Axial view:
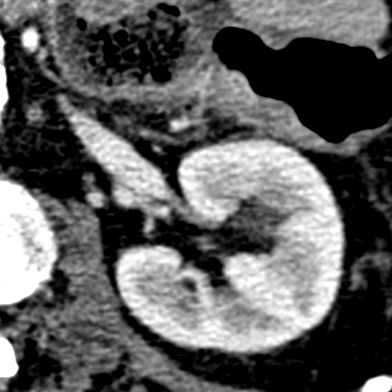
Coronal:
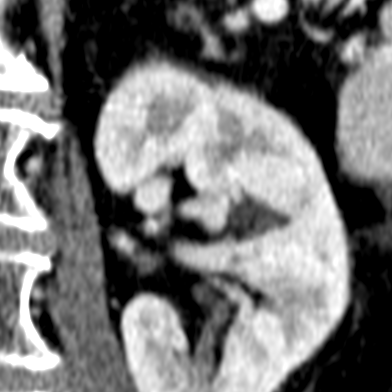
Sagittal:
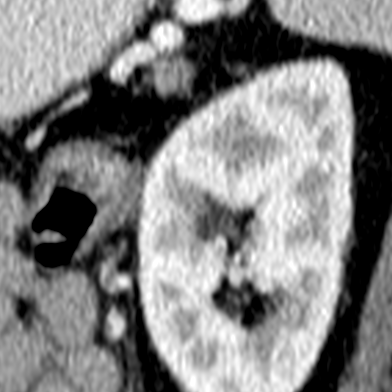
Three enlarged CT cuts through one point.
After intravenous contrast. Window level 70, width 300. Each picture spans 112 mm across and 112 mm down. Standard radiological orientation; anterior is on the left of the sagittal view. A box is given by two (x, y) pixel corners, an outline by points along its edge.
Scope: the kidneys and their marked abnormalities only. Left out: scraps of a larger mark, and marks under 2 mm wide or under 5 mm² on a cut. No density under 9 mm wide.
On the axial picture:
Left kidney tissue: outline (237, 141) (280, 141) (288, 144) (296, 152) (302, 152) (306, 159) (319, 169) (322, 178) (327, 180) (336, 208) (341, 211) (341, 218) (344, 222) (344, 262) (341, 265) (341, 287) (336, 289) (336, 300) (333, 303) (333, 309) (322, 317) (321, 323) (307, 329) (302, 337) (297, 337) (291, 340) (288, 345) (274, 351) (223, 351) (219, 348) (179, 346) (173, 340) (162, 337) (154, 329) (137, 320) (131, 309) (126, 306) (123, 301) (123, 295) (120, 292) (117, 264) (124, 249) (129, 249) (132, 246) (163, 246) (167, 249) (172, 249) (173, 253) (180, 260) (183, 260) (188, 268) (208, 274) (209, 281) (212, 284) (221, 287) (225, 283) (225, 261) (232, 254) (265, 254) (267, 249) (275, 244) (271, 238) (277, 234) (278, 227) (291, 214) (287, 210) (273, 207) (268, 202) (251, 194) (247, 196) (244, 201) (238, 202) (227, 218) (221, 221) (209, 221) (195, 212) (183, 184) (178, 181) (178, 164) (182, 163) (190, 152) (209, 149) (212, 144) (233, 144); the slice crosses its interpolar region.
- The left kidney has a focal lesion of 16 x 14 mm, anterior part, outline (252, 194) (266, 202) (269, 202) (274, 207) (279, 207) (282, 210) (288, 210) (291, 215) (278, 228) (278, 232) (275, 237) (268, 238) (266, 240) (249, 238) (234, 224) (234, 219) (242, 212) (245, 197); about 15 HU inside, hypodense to the adjacent parenchyma (135 HU).
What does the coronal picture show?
Left kidney tissue: outline (150, 62) (164, 62) (172, 66) (185, 68) (213, 83) (221, 83) (242, 89) (257, 98) (265, 100) (272, 108) (280, 111) (290, 119) (303, 133) (305, 139) (317, 153) (322, 170) (329, 182) (333, 201) (344, 226) (349, 253) (347, 305) (342, 319) (337, 323) (329, 339) (289, 376) (277, 391) (141, 391) (135, 381) (123, 342) (123, 313) (130, 302) (144, 294) (155, 295) (171, 302) (183, 323) (186, 351) (189, 359) (213, 368) (218, 366) (225, 358) (227, 332) (239, 312) (245, 307) (260, 307) (263, 302) (258, 294) (245, 286) (243, 274) (246, 259) (273, 226) (285, 225) (289, 222) (287, 216) (269, 208) (251, 194) (245, 194) (238, 201) (223, 192) (204, 191) (190, 183) (185, 172) (176, 165) (165, 168) (158, 177) (150, 182) (141, 184) (132, 192) (118, 193) (112, 191) (96, 156) (97, 127) (109, 95) (122, 78) (134, 68) (cut off by the picture's edge).
16 x 12 mm focal lesion of the left kidney, interpolar region, outline (245, 194) (252, 194) (256, 198) (262, 200) (270, 208) (288, 216) (289, 223) (286, 225) (274, 226) (266, 235) (251, 236) (246, 234) (236, 225) (235, 217) (232, 213) (234, 205) (239, 203).
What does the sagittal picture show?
Left kidney tissue: (134, 53)-(358, 391).
- Focal lesion of the left kidney, anterior interpolar region, 15 x 10 mm, at (196, 191)-(242, 238).
Axial (232, 192)-(293, 242), coronal (230, 192)-(291, 238) and sagittal (196, 191)-(242, 238) show the same focal lesion: left kidney, anterior interpolar region, 16 mm wide, 13 mm deep and 12 mm tall on these cuts.